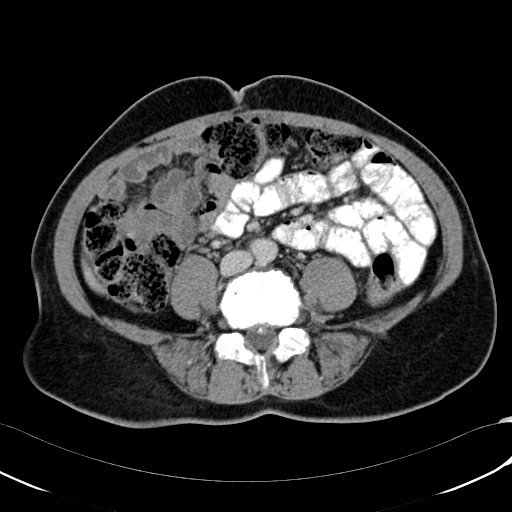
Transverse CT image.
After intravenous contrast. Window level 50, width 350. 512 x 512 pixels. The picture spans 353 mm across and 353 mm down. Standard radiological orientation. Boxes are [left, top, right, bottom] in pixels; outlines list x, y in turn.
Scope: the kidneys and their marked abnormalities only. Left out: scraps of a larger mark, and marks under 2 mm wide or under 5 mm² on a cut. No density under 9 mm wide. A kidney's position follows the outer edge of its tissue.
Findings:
The slice lies below the level of the kidneys, by less than 3 cm; no kidney tissue is cut.